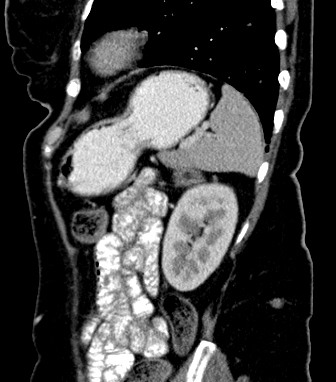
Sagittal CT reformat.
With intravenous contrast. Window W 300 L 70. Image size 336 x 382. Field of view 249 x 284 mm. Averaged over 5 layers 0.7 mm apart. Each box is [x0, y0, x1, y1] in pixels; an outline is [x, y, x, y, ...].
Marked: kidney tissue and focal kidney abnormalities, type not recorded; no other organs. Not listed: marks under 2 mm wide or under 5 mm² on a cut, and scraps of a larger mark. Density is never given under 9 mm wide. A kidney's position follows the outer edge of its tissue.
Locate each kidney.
Left kidney tissue: outline [201, 183, 218, 183, 226, 185, 234, 191, 238, 203, 238, 218, 236, 229, 228, 251, 213, 273, 195, 290, 189, 292, 180, 292, 175, 290, 171, 286, 166, 279, 163, 271, 163, 242, 170, 217, 178, 201, 187, 190].
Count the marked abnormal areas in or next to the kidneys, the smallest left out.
None.
The left kidney shows no marked abnormality here.